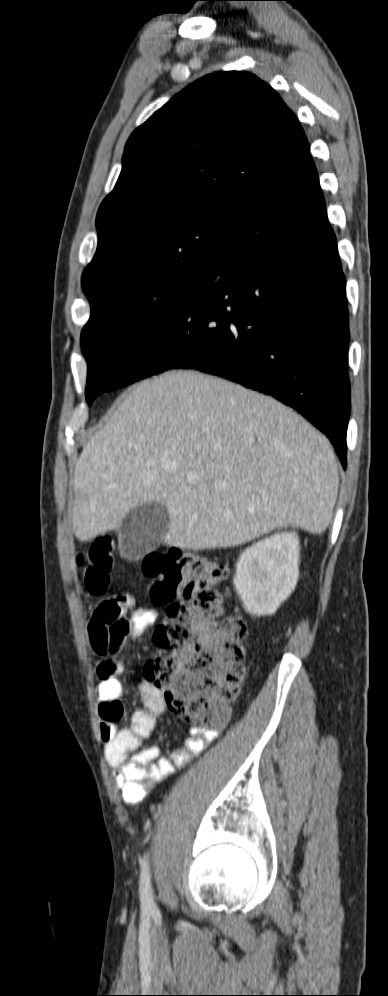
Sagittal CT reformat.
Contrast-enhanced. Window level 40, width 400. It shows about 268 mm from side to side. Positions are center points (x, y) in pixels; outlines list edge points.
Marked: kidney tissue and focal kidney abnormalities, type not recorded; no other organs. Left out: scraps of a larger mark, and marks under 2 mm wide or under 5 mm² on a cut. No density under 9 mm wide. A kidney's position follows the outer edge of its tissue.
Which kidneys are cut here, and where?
Right kidney tissue: outline (283, 532) (287, 532) (289, 534) (296, 534) (298, 542) (297, 582) (289, 597) (279, 606) (273, 614) (262, 614) (260, 616) (250, 614) (247, 611) (246, 606) (242, 600) (239, 598) (240, 592) (235, 586) (235, 575) (237, 572) (236, 564) (240, 559) (241, 554) (246, 549) (261, 542) (265, 538) (269, 538) (273, 534) (281, 534).
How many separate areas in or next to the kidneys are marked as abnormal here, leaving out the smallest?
None.
The right kidney shows no marked lesion here.